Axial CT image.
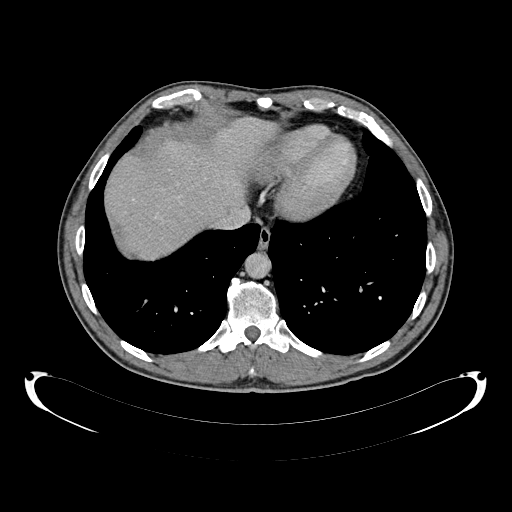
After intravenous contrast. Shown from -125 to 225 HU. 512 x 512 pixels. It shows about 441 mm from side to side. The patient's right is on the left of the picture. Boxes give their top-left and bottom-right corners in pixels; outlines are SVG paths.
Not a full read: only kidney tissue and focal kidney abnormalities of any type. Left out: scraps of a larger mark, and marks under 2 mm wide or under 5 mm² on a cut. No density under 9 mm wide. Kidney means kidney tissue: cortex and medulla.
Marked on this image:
No kidney is on this slice, which lies roughly 6 cm above the level of the kidneys.